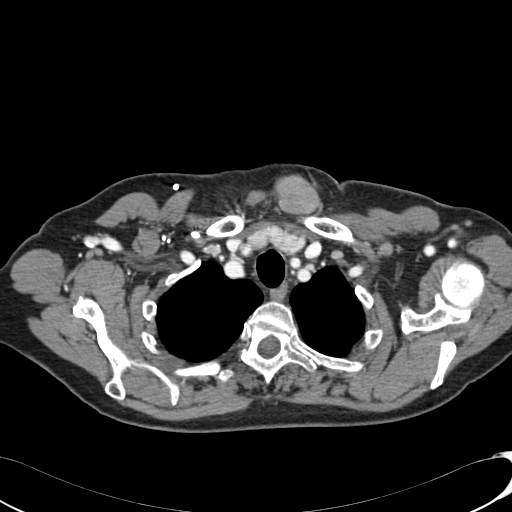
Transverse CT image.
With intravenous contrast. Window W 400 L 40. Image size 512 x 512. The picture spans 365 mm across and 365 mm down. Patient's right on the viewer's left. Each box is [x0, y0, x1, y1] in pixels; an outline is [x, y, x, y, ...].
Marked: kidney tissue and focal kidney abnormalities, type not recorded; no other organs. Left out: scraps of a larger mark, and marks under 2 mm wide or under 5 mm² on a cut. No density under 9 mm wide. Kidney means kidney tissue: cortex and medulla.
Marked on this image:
The slice lies above the level of the kidneys, by about 21 cm; no kidney tissue is cut.